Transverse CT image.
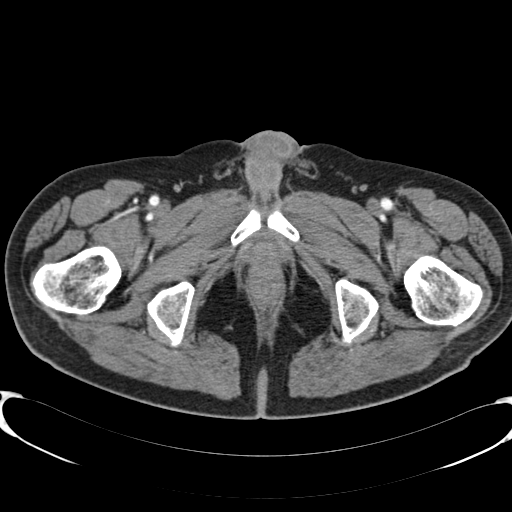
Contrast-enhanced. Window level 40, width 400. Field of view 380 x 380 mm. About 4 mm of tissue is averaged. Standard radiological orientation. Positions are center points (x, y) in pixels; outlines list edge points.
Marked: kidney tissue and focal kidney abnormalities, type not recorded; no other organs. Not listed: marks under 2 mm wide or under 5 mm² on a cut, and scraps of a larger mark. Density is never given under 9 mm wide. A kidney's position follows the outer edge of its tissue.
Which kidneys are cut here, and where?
The slice lies below the level of the kidneys, by about 24 cm; no kidney tissue is cut.
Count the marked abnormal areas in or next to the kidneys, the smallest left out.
None.